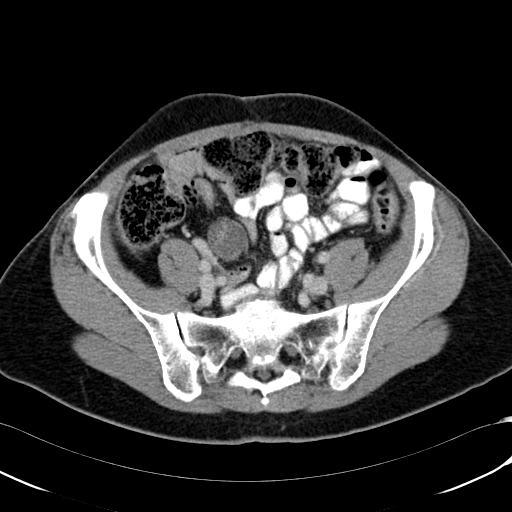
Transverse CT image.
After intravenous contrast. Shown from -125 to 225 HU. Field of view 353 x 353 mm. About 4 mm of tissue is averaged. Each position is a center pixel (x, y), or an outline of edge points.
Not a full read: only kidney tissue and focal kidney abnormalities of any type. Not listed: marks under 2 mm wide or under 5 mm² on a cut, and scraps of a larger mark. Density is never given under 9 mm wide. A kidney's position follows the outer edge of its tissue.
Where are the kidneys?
This slice is roughly 7 cm below the level of the kidneys and shows no kidney.
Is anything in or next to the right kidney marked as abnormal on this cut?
No.
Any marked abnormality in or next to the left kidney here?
No.